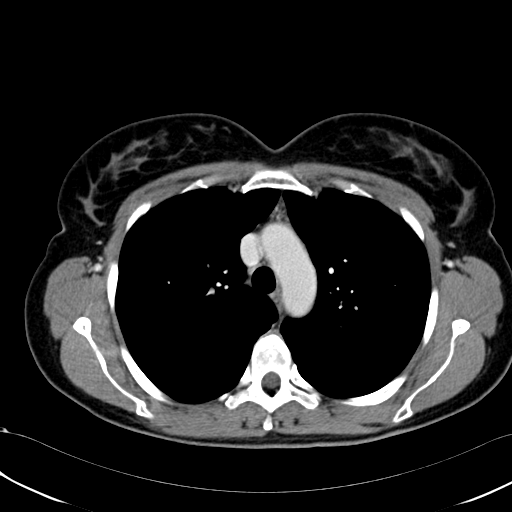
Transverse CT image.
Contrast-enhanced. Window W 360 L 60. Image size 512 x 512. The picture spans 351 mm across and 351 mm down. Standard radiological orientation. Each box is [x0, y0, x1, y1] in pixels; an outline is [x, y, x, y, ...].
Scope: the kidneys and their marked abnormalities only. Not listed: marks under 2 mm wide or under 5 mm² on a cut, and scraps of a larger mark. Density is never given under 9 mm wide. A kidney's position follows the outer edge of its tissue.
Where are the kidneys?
The slice lies above the level of the kidneys, by roughly 16 cm; no kidney tissue is cut.
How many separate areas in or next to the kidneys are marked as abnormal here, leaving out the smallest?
None.